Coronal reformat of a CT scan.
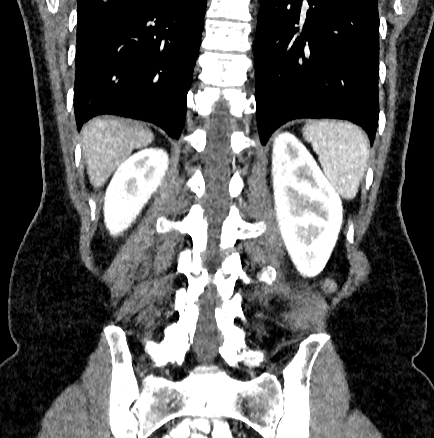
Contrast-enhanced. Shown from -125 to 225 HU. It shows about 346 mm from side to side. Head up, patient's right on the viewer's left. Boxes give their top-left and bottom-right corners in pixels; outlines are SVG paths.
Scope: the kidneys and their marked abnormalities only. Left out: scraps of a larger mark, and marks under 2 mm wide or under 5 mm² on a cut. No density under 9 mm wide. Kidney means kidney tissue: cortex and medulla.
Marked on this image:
The right renal parenchyma is at x1=101 y1=147 x2=171 y2=238. Left kidney tissue: x1=269 y1=131 x2=344 y2=278.
No abnormality is recorded in either kidney on this cut.